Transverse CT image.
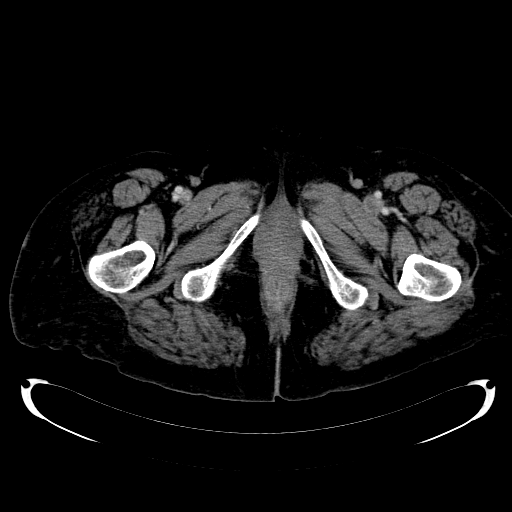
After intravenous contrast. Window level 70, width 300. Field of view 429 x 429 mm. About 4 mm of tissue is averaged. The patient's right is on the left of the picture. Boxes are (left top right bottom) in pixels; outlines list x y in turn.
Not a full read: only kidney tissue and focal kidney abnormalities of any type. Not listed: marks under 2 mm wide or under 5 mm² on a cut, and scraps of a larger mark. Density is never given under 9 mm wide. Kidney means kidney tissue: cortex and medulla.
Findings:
The slice lies below the level of the kidney, by roughly 21 cm; no kidney tissue is cut.